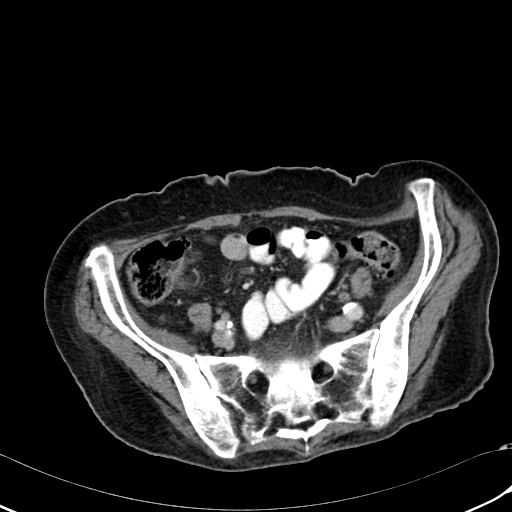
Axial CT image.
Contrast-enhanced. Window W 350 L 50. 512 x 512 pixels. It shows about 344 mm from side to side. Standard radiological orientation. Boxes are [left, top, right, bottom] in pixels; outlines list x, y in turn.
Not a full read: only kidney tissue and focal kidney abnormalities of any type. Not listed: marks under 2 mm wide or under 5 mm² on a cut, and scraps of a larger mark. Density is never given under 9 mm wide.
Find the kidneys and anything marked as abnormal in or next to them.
No kidney is on this slice, which lies roughly 7 cm below the level of the kidneys.